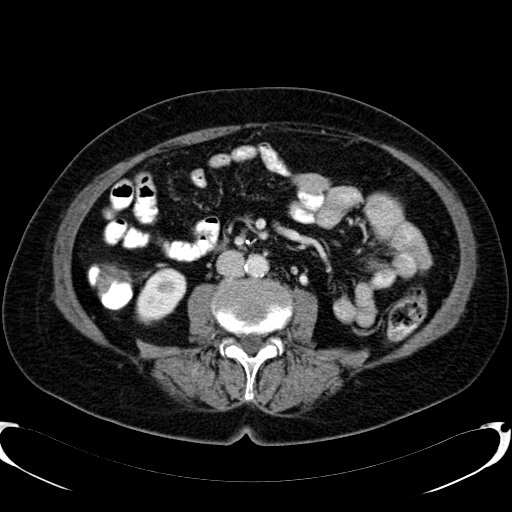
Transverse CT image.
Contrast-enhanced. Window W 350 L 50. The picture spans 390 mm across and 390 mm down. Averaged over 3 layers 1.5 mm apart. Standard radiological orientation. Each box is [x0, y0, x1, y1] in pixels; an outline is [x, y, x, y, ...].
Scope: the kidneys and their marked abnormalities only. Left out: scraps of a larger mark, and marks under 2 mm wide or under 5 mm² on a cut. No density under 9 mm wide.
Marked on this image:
The right renal parenchyma is at [135, 267, 188, 325], cut through its lower pole. The left kidney is not seen on this cut.
No focal abnormality is marked in the right kidney on this image.